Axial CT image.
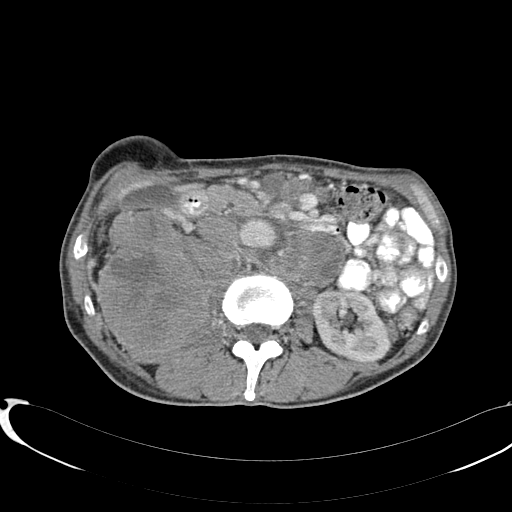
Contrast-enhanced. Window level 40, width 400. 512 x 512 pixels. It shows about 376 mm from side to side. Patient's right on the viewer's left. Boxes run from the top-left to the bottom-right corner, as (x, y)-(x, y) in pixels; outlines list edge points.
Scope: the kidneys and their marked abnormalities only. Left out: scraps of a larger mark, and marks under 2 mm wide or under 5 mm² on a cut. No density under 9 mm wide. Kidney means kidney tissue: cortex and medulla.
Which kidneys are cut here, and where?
This cut lies at the very end of the right kidney. Left kidney (312, 289)-(393, 363).
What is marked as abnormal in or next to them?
No focal lesion is recorded in the left kidney on this cut.